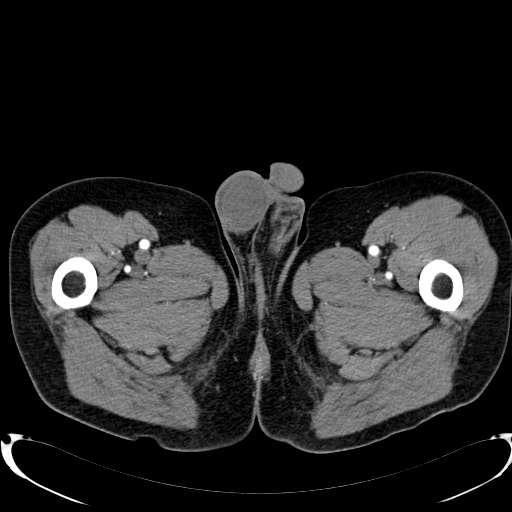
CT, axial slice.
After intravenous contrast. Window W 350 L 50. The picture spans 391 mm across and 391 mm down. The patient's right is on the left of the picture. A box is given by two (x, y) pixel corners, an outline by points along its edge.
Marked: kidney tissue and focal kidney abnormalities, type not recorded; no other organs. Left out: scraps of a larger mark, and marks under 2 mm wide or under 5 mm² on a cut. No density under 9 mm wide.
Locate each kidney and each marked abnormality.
No kidney is on this slice, which lies roughly 26 cm below the level of the kidney.